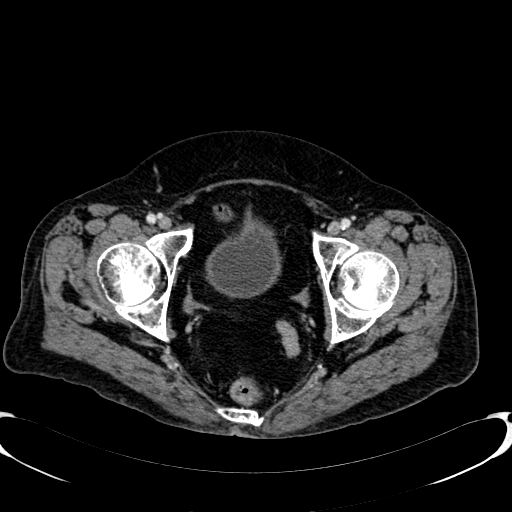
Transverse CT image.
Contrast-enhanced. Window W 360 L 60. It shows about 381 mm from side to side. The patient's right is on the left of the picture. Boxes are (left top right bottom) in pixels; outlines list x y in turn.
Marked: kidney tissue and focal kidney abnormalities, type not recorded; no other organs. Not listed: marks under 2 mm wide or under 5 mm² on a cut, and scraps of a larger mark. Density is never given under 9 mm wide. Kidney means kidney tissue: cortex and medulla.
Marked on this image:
This slice is roughly 13 cm below the level of the kidney and shows no kidney.